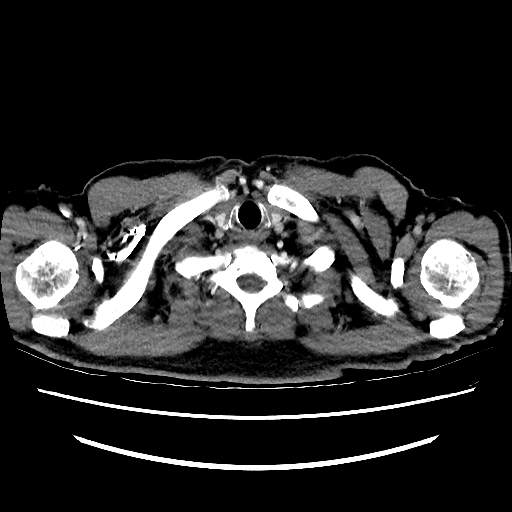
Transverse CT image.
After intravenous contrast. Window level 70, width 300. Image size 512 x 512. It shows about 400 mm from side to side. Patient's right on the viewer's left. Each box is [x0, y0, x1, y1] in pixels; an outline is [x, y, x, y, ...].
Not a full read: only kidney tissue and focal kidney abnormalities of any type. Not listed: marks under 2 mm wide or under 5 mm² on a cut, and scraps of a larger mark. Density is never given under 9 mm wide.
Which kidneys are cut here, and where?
This slice is roughly 24 cm above the level of the kidneys and shows no kidney.
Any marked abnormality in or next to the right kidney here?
No.
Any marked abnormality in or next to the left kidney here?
No.